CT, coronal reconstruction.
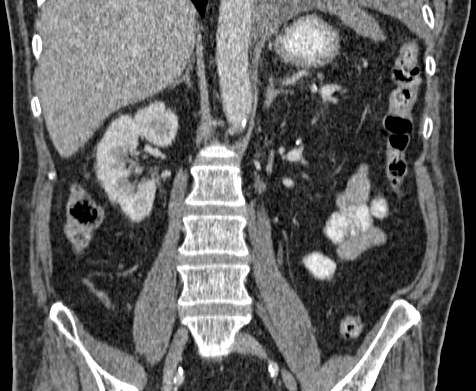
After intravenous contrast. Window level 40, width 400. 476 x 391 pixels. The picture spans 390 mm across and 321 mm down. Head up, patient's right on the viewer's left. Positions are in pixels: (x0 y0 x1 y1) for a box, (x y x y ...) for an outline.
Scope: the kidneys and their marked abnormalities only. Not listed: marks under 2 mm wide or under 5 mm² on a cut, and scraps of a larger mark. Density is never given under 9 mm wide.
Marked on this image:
Right kidney (94 100 179 225). The left kidney is not seen on this cut.
No focal abnormality is marked in the right kidney on this image.